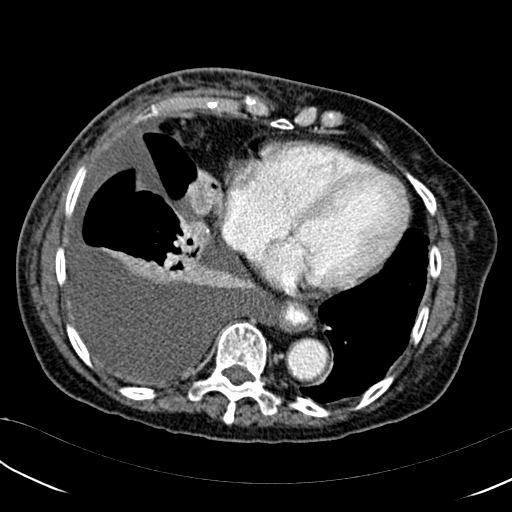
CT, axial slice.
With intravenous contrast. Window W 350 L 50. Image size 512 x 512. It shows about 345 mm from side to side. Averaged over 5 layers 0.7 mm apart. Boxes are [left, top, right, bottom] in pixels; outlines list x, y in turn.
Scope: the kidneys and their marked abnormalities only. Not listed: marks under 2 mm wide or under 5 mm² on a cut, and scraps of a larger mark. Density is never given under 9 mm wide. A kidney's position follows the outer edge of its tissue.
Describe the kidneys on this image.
The slice lies above the level of the kidney, by about 6 cm; no kidney tissue is cut.